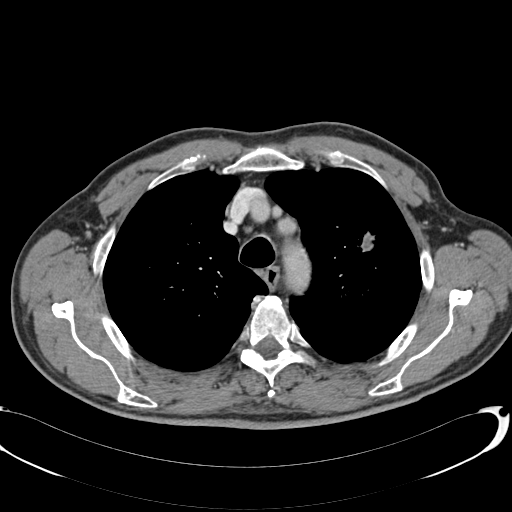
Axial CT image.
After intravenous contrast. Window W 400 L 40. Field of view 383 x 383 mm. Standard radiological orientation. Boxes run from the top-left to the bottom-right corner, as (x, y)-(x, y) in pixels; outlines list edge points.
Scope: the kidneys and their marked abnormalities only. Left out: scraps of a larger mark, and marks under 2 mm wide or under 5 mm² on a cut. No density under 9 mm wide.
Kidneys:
The slice lies above the level of the kidneys, by about 24 cm; no kidney tissue is cut.